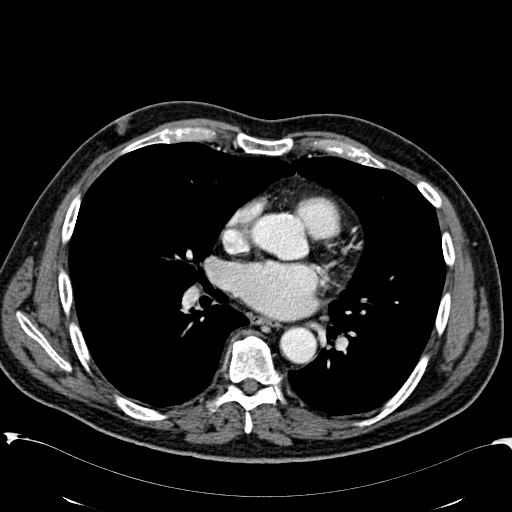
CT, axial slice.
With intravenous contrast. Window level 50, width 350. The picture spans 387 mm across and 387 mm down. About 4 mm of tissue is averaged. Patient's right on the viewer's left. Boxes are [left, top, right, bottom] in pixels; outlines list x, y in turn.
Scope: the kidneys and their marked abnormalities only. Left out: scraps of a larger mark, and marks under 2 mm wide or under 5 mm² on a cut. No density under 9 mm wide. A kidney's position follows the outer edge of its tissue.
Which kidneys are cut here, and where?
This slice is roughly 11 cm above the level of the kidneys and shows no kidney.
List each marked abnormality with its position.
None.